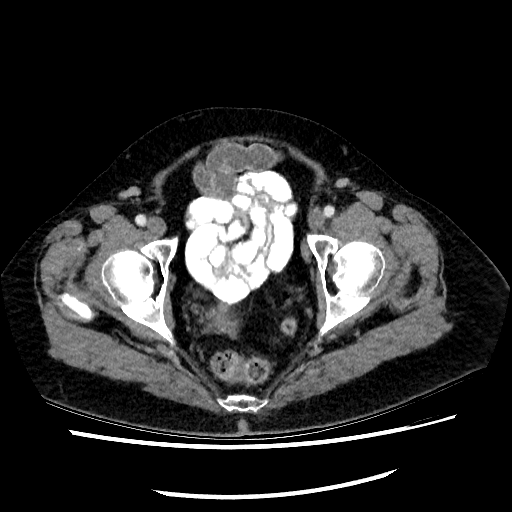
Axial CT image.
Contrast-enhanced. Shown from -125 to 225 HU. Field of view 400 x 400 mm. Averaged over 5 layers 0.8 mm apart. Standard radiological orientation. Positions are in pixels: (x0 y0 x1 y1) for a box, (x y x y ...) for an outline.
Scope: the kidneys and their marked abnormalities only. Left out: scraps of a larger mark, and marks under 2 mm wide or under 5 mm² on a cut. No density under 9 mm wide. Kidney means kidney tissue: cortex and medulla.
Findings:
No kidney is on this slice, which lies about 13 cm below the level of the kidneys.